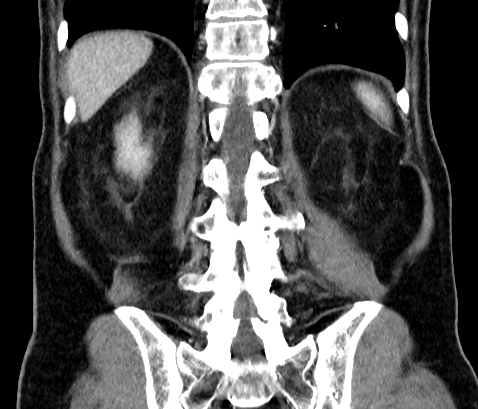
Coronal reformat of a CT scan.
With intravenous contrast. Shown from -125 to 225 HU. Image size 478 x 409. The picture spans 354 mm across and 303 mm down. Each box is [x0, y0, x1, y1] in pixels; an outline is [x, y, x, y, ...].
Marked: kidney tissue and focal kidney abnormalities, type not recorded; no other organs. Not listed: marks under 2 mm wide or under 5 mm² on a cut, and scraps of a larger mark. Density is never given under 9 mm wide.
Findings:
Right kidney [114, 116, 151, 180]. No left kidney on this image.
The right kidney shows no marked focal abnormality here.